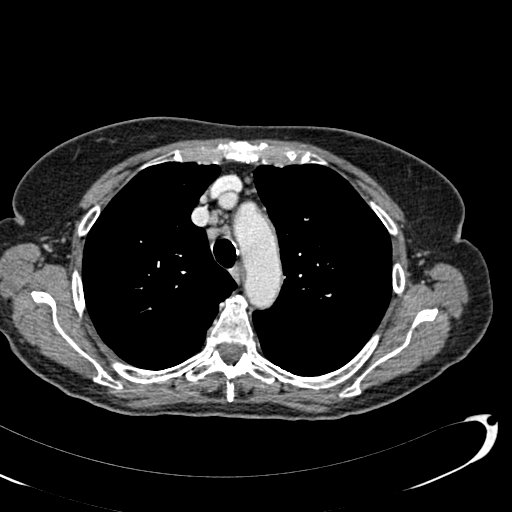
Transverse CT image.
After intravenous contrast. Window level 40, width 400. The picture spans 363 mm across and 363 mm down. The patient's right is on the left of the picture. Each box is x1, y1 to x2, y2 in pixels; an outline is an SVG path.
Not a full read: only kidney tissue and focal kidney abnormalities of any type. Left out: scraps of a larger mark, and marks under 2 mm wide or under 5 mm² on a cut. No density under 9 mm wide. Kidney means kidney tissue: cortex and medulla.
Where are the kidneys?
This slice is roughly 20 cm above the level of the kidneys and shows no kidney.
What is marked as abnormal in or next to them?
None.